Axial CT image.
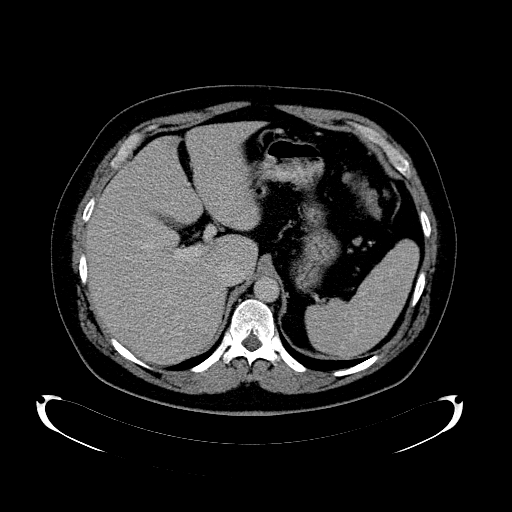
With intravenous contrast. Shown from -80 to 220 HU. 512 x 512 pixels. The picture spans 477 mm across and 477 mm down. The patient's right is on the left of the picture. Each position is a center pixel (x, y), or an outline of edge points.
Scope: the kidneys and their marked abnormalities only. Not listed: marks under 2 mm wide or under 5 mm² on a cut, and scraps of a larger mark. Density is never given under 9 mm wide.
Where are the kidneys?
This slice is less than 3 cm above the level of the kidneys and shows no kidney.
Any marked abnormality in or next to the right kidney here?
No.
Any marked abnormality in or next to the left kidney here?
No.